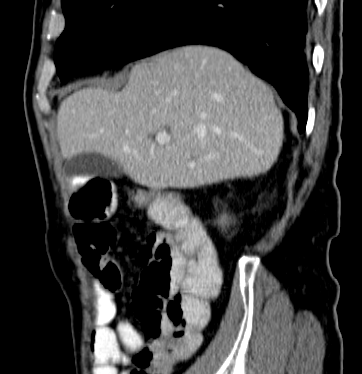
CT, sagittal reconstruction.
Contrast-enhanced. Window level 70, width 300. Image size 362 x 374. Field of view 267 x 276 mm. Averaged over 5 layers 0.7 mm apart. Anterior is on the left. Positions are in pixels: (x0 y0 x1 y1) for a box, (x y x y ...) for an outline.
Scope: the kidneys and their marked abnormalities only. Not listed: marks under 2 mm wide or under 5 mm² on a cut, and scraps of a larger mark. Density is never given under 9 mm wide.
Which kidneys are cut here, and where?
On the right, this cut meets only the focal abnormality; it joins the kidney tissue on other slices.
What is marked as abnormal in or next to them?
Right renal focal abnormality, at (225 215 239 224); seen only at its margin on this cut.